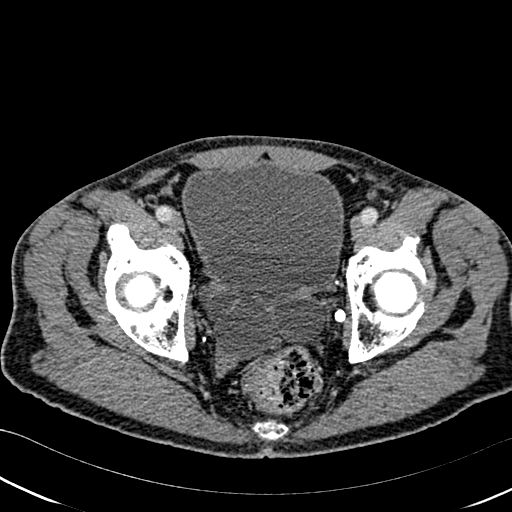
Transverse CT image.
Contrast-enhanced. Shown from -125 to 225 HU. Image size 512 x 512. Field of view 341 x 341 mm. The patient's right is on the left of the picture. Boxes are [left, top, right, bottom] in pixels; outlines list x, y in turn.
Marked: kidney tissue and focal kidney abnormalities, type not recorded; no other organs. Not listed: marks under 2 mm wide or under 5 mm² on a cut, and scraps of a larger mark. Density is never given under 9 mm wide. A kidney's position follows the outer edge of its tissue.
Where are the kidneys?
No kidney is on this slice, which lies about 16 cm below the level of the kidneys.
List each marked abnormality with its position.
None.